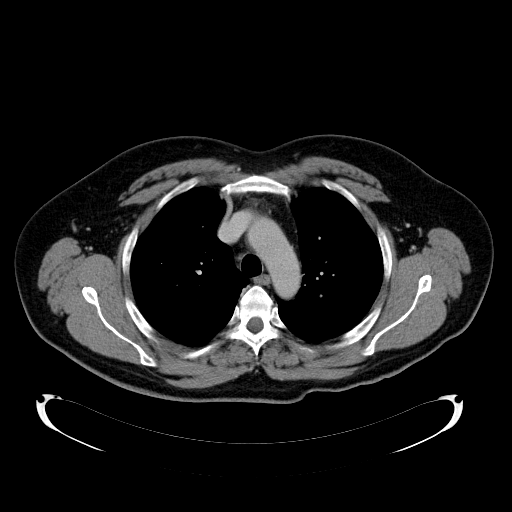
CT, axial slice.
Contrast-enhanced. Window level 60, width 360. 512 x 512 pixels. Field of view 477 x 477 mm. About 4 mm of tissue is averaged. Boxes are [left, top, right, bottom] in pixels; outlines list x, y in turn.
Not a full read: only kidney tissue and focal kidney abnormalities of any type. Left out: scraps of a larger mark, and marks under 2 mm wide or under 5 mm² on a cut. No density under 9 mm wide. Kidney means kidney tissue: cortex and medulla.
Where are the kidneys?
This slice is roughly 20 cm above the level of the kidneys and shows no kidney.
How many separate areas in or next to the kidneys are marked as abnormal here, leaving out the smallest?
None.